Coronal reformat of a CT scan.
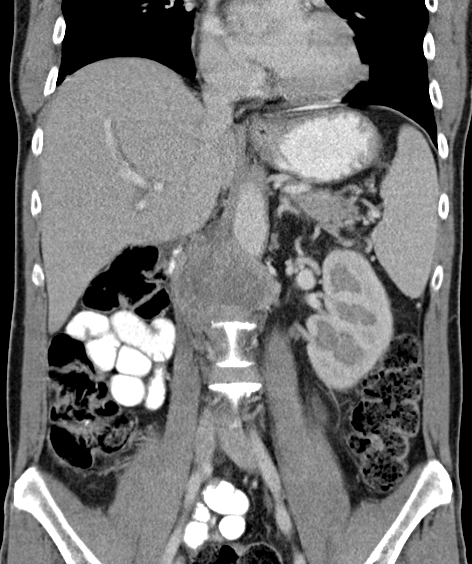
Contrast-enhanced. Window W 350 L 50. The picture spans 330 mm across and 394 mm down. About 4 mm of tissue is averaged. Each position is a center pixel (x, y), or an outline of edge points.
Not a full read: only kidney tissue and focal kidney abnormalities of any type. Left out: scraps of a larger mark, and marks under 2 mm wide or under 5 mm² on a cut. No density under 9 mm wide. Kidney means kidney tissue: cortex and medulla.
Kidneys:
The right kidney is not seen on this cut. Left kidney tissue: outline (345, 248) (361, 253) (370, 262) (390, 302) (393, 316) (393, 335) (388, 350) (375, 365) (371, 372) (351, 388) (347, 390) (337, 390) (325, 384) (320, 379) (311, 364) (307, 352) (307, 321) (314, 314) (326, 315) (328, 313) (324, 301) (324, 291) (322, 288) (322, 269) (324, 261) (331, 251) (334, 249).
No focal abnormality is marked in the left kidney on this image.